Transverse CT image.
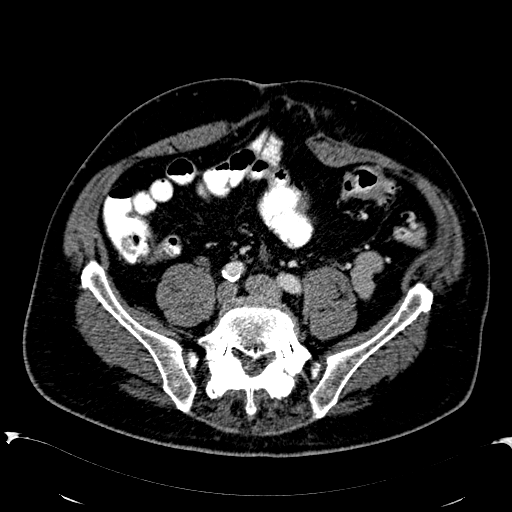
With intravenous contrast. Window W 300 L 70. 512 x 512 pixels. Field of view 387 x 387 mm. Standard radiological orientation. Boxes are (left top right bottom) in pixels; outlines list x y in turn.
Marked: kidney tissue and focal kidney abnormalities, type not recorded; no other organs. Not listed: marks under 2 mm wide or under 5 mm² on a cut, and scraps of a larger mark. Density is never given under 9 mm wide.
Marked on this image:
This slice is about 6 cm below the level of the kidneys and shows no kidney.